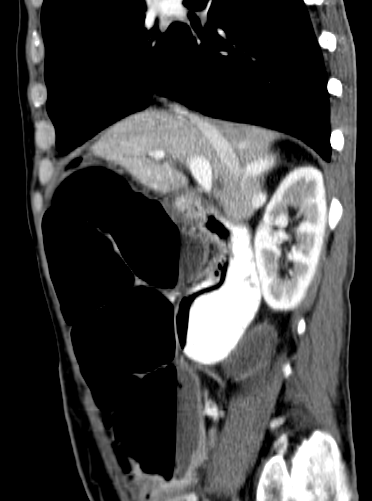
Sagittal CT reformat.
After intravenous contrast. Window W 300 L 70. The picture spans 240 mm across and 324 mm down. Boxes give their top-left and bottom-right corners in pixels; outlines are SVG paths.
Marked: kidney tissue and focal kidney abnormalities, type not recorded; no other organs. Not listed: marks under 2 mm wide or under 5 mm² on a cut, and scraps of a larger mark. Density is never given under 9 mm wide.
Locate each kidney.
Right kidney tissue: outline M306 165H313L322 174L323 185L326 195V225L320 245V255L311 283L306 294L298 305L292 310L274 309L270 306L265 296L262 294V280L257 265V254L255 248L256 232L260 224L263 222L266 209L277 189L289 174L300 167Z.
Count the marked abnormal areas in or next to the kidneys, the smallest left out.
None.
No focal abnormality is marked in the right kidney on this image.